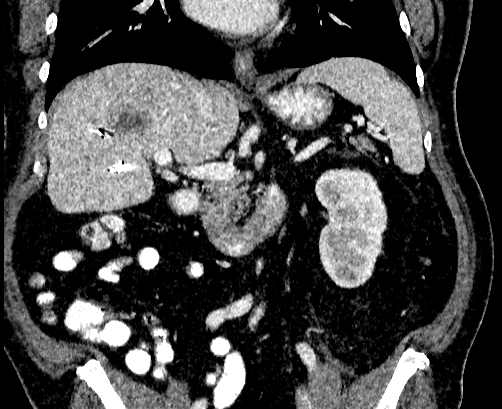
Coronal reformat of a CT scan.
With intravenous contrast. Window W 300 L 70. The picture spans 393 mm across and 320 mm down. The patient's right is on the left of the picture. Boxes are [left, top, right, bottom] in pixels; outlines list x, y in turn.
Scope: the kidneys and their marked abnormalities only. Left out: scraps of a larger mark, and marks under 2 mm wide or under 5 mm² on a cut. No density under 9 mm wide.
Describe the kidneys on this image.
No right kidney on this image. Left kidney tissue: [314, 169, 388, 290].
The left kidney shows no marked focal abnormality here.